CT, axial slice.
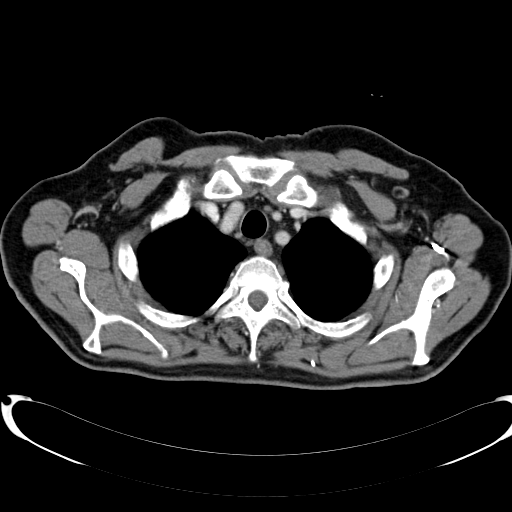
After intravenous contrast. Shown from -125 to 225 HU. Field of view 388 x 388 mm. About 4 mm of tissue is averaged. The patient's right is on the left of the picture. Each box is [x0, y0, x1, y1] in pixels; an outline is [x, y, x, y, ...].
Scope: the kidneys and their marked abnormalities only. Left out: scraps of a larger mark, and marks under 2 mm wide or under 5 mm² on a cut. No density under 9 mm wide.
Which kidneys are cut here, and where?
The slice lies above the level of the kidneys, by roughly 26 cm; no kidney tissue is cut.
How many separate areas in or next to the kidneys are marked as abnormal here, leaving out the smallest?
None.